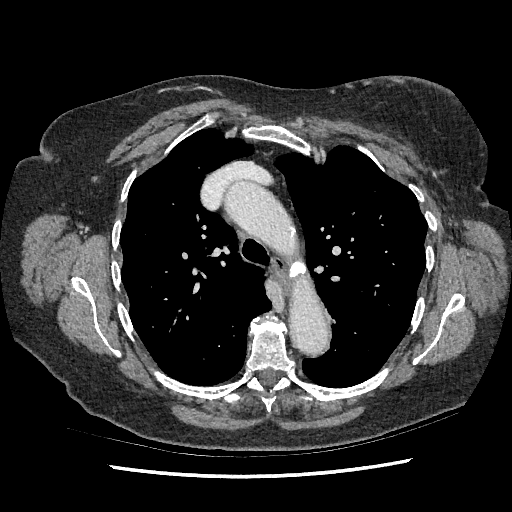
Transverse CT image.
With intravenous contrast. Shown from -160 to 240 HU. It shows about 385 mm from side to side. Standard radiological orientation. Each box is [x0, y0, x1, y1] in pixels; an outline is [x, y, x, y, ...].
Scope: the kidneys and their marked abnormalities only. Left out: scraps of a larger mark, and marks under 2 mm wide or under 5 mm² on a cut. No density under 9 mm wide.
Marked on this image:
The slice lies above the level of the kidneys, by roughly 12 cm; no kidney tissue is cut.